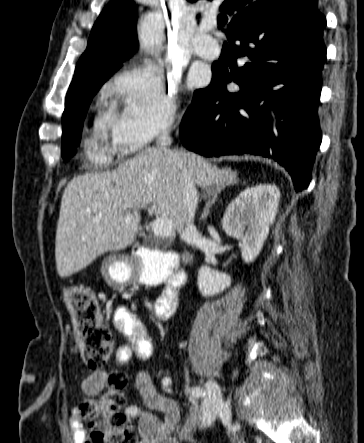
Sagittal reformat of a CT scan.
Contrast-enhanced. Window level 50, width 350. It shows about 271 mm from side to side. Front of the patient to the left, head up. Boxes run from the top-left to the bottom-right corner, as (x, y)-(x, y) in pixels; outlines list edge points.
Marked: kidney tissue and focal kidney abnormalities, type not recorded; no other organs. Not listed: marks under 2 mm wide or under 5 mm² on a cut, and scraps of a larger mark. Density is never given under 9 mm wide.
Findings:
Right kidney tissue: in two parts, outline (203, 264) (208, 264) (213, 270) (215, 270) (217, 272) (223, 272) (228, 276) (231, 280) (229, 286) (218, 294) (210, 294) (208, 296) (204, 296) (201, 294) (198, 290) (198, 272) and outline (261, 183) (272, 183) (281, 192) (278, 203) (279, 209) (268, 233) (268, 238) (265, 241) (259, 254) (252, 262) (244, 262) (241, 255) (241, 249) (239, 246) (238, 239) (233, 236) (229, 236) (223, 230) (222, 220) (225, 210) (229, 204) (243, 190).
The right kidney shows no marked focal lesion here.